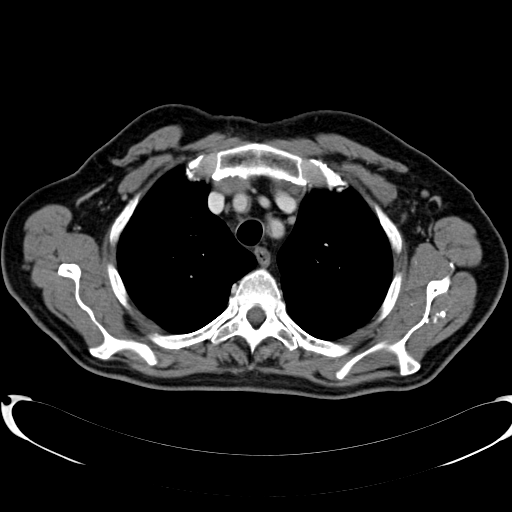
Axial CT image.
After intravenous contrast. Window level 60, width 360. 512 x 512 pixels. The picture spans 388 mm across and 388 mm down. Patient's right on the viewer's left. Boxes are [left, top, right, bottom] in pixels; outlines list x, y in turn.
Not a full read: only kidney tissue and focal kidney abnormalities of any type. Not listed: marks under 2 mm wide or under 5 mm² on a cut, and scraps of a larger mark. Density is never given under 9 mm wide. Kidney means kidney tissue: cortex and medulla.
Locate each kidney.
No kidney is on this slice, which lies roughly 24 cm above the level of the kidneys.
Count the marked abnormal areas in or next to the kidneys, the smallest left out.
None.